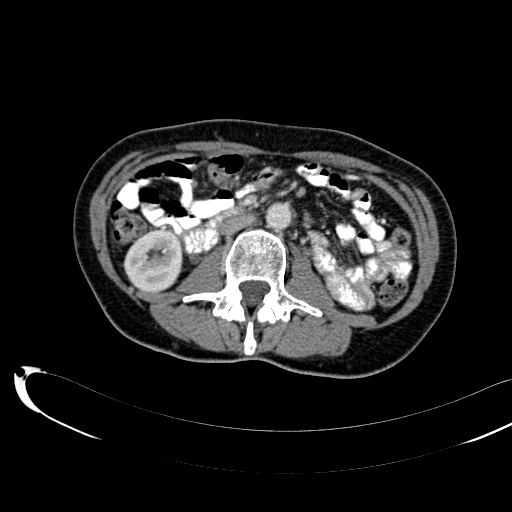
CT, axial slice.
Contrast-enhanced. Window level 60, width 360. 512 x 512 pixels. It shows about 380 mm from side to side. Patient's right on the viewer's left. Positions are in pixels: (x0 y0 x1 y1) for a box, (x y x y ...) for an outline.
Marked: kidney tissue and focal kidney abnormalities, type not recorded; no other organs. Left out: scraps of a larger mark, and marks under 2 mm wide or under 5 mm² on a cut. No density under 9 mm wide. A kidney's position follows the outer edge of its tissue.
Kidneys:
Right kidney (122 228 184 296), at the level of its lower pole. The left kidney is not seen on this cut.
The right kidney shows no marked lesion here.